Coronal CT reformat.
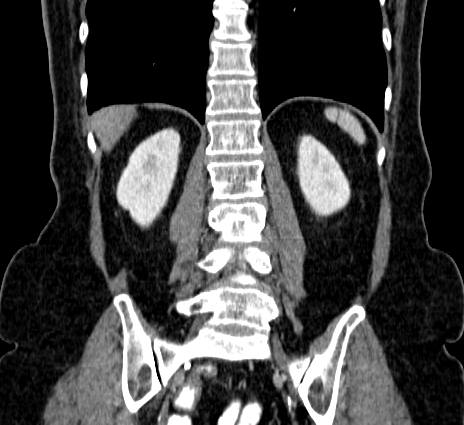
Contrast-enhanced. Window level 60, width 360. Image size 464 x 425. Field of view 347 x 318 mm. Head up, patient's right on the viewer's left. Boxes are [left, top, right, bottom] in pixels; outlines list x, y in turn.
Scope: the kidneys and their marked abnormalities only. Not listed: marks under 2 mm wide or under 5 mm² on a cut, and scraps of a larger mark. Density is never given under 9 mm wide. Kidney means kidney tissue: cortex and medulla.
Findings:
Right kidney tissue: [114, 126, 183, 230]. Left kidney tissue: [296, 134, 353, 219].
Focal abnormality of the left kidney, at [322, 222, 328, 227]; smaller than 5 mm in this plane.
The right kidney shows no marked focal abnormality here.